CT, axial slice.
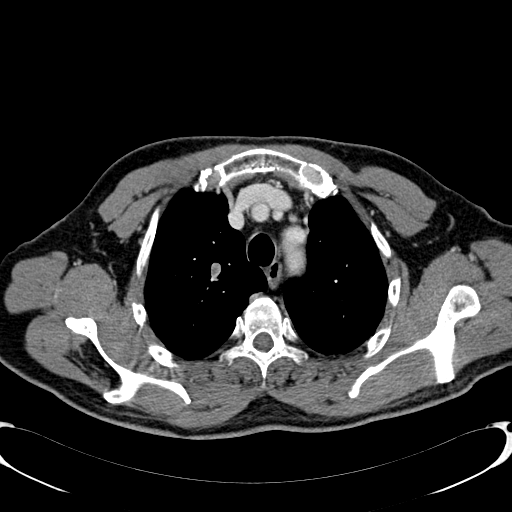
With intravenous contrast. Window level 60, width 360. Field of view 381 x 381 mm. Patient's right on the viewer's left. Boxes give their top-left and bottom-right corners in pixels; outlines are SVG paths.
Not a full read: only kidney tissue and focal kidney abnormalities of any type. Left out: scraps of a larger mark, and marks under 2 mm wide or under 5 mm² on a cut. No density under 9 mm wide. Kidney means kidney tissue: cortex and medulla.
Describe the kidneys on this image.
The slice lies above the level of the kidneys, by roughly 23 cm; no kidney tissue is cut.